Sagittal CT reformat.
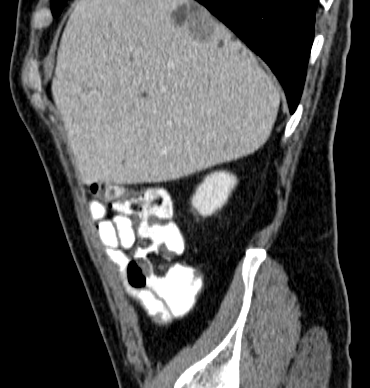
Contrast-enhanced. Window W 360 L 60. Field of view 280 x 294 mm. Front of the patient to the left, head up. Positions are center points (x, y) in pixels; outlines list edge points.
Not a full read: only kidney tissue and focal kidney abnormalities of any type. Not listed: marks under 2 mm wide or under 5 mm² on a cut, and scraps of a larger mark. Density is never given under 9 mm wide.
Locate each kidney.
Right kidney tissue: outline (214, 172) (227, 172) (231, 174) (236, 178) (236, 184) (232, 189) (226, 203) (221, 208) (210, 216) (200, 216) (194, 212) (192, 206) (192, 198) (195, 190) (201, 182) (207, 176).
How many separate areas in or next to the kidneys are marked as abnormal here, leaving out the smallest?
None.
No focal abnormality is recorded in the right kidney on this cut.